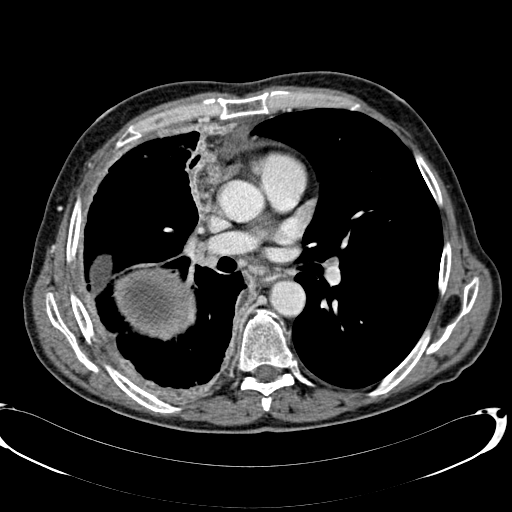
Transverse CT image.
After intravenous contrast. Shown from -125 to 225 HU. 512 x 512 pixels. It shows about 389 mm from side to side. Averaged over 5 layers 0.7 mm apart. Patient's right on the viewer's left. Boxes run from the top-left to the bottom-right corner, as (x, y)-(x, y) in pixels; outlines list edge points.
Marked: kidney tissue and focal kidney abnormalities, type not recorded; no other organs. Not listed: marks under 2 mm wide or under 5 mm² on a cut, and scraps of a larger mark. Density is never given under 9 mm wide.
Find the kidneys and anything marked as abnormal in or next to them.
The slice lies above the level of the kidney, by about 14 cm; no kidney tissue is cut.